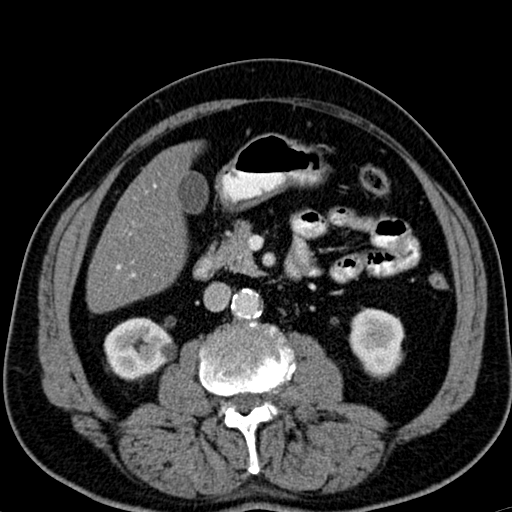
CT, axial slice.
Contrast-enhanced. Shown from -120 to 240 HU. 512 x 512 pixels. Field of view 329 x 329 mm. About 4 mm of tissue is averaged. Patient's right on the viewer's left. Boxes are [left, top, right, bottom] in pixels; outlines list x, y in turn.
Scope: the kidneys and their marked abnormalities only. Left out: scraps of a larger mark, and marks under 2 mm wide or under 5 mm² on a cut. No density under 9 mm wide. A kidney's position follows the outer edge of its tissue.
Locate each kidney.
Right kidney tissue: outline [131, 319, 149, 319, 158, 328, 165, 332, 169, 338, 174, 343, 166, 345, 162, 349, 163, 352, 168, 359, 167, 364, 163, 365, 154, 372, 136, 378, 124, 377, 114, 371, 111, 367, 109, 359, 106, 354, 106, 341, 108, 336, 113, 331, 116, 330, 118, 326], cut through its lower third. Left kidney tissue: [349, 307, 405, 377], at the level of its lower third.
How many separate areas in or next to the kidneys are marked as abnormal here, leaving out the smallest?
One.
- The right kidney has a focal abnormality of 1.1 x 1.1 cm, medial part, at [161, 343, 178, 361]; about 10 HU inside, near water density.